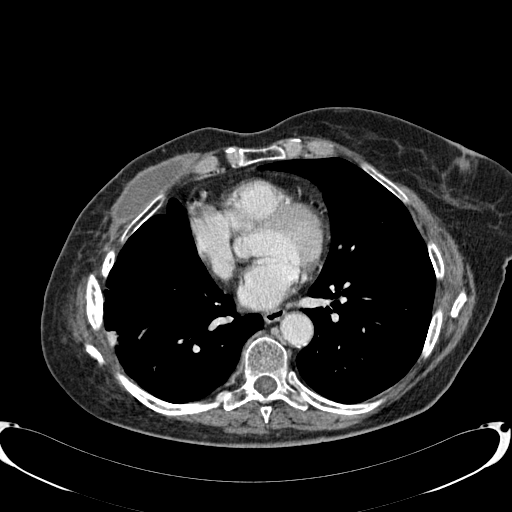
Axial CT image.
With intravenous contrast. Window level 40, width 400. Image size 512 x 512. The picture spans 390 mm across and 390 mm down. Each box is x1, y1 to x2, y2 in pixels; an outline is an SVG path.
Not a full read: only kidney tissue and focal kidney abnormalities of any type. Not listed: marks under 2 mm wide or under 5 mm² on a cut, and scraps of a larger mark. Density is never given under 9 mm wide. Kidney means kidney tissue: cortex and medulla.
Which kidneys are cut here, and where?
The slice lies above the level of the kidney, by about 11 cm; no kidney tissue is cut.
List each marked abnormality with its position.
None.